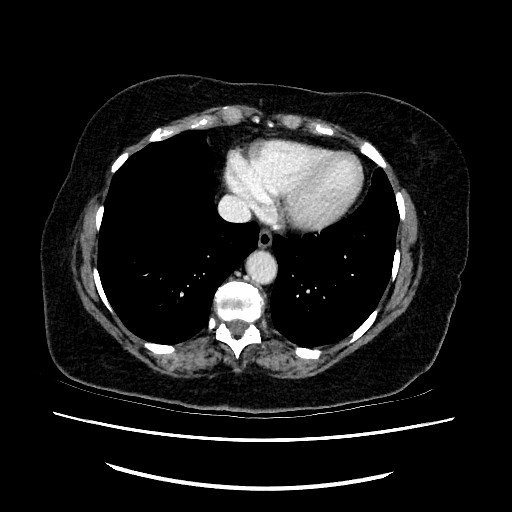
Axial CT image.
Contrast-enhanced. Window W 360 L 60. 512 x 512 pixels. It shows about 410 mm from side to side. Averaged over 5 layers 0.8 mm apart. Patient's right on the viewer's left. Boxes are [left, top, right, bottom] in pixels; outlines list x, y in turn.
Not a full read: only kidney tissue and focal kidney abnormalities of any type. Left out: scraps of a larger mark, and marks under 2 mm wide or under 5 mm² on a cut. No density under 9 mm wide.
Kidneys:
No kidney is on this slice, which lies roughly 6 cm above the level of the kidneys.